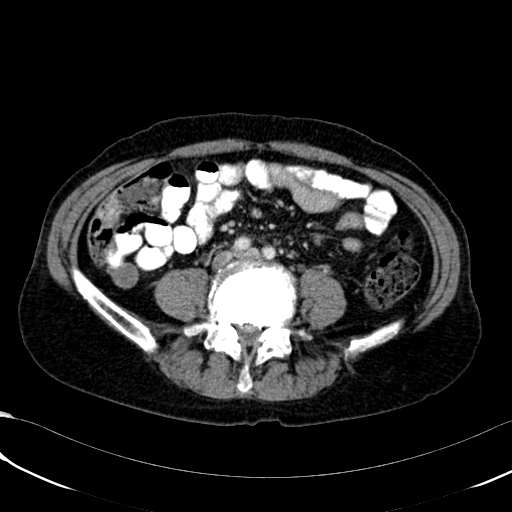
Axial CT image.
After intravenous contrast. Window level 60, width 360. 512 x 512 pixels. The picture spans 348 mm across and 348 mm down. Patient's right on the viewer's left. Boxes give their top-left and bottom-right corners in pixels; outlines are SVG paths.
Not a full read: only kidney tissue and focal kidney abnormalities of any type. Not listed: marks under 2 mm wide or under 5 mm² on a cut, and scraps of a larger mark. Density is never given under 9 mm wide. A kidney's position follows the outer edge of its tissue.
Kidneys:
The slice lies below the level of the kidneys, by less than 3 cm; no kidney tissue is cut.